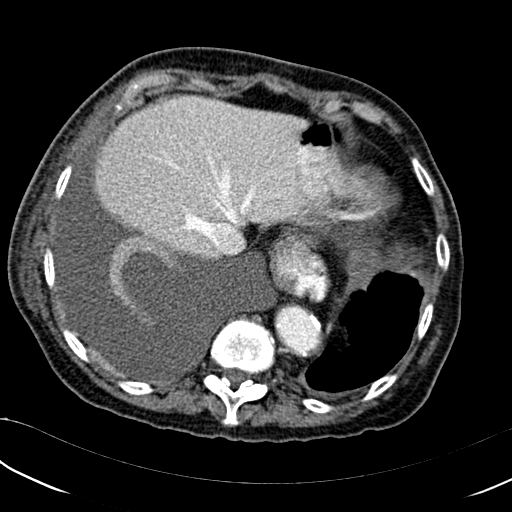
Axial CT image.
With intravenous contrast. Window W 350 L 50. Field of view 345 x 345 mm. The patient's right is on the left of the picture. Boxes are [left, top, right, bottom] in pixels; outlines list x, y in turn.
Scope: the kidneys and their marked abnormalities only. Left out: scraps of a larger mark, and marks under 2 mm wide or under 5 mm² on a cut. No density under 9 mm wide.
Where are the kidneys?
No kidney is on this slice, which lies about 3 cm above the level of the kidney.
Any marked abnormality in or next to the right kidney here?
No.
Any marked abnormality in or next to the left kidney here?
No.